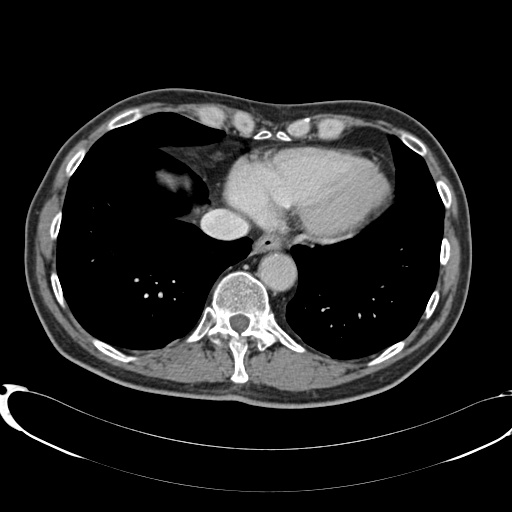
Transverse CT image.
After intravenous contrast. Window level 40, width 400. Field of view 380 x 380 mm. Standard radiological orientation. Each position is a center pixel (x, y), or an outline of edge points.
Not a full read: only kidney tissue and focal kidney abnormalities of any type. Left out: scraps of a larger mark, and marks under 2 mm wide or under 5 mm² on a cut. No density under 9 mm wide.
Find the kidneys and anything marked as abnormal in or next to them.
This slice is about 10 cm above the level of the kidney and shows no kidney.